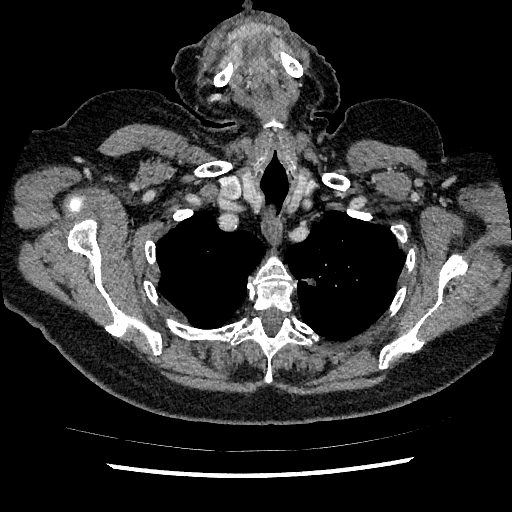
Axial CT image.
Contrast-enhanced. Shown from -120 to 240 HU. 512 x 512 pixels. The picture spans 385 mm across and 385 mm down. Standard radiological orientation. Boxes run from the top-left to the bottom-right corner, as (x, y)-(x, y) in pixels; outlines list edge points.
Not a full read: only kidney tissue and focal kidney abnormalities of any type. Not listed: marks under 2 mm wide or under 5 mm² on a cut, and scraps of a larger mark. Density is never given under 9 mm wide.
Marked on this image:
This slice is roughly 18 cm above the level of the kidneys and shows no kidney.